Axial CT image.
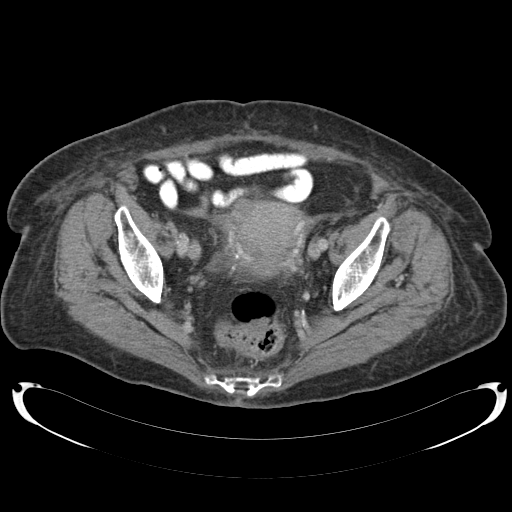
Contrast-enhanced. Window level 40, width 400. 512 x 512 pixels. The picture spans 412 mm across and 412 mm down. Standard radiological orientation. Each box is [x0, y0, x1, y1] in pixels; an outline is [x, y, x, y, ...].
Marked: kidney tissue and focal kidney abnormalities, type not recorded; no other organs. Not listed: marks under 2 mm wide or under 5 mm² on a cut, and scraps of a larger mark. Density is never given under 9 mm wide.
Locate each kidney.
The slice lies below the level of the kidneys, by about 12 cm; no kidney tissue is cut.
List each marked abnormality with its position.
None.